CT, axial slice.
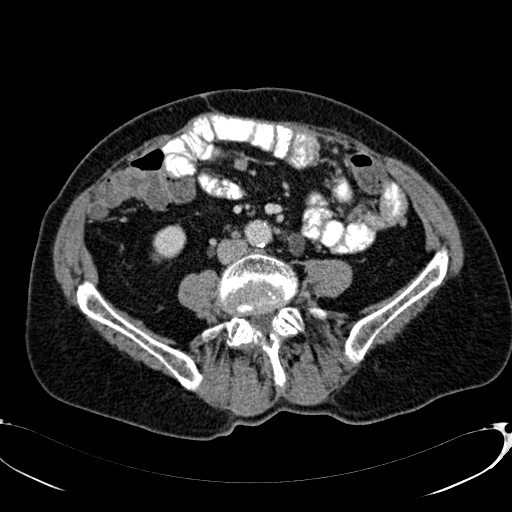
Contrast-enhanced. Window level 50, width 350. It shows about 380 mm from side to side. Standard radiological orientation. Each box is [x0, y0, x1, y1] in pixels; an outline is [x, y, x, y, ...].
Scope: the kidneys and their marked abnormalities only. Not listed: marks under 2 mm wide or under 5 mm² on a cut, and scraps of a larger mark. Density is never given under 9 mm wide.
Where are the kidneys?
Right kidney tissue: [153, 225, 187, 259]. No left kidney on this image.
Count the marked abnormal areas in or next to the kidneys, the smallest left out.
None.
No focal abnormality is marked in the right kidney on this image.